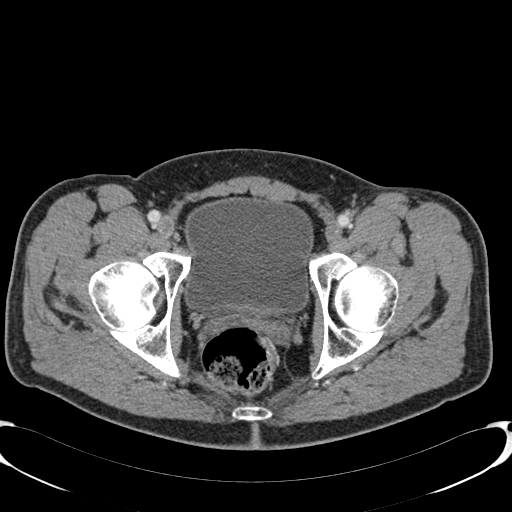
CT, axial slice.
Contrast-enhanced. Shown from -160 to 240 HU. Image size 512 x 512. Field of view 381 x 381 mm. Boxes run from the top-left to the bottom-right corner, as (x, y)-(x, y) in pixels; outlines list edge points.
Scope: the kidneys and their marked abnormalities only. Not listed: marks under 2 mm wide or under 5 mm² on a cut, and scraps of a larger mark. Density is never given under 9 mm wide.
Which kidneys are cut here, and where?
This slice is roughly 20 cm below the level of the kidneys and shows no kidney.
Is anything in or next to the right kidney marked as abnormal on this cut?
No.
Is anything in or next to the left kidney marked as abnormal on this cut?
No.